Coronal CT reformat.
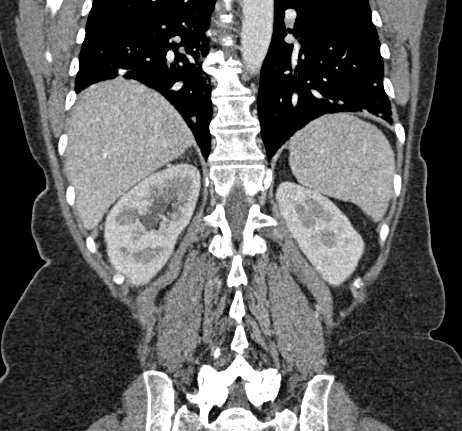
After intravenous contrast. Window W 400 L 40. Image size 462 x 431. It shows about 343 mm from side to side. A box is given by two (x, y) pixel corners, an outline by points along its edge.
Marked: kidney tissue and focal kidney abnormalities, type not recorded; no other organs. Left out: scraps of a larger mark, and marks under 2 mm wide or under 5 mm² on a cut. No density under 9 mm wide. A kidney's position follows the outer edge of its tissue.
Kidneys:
Right kidney (102, 162)-(202, 288). Left kidney tissue: (275, 179)-(367, 290).
No focal abnormality is marked in either kidney on this image.